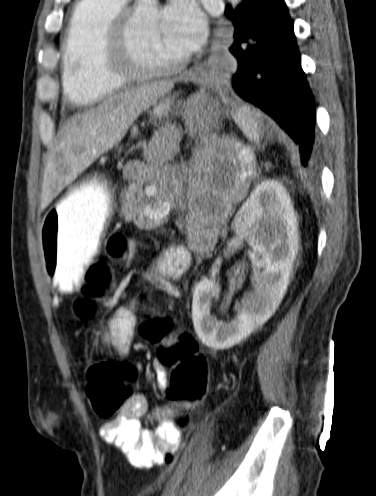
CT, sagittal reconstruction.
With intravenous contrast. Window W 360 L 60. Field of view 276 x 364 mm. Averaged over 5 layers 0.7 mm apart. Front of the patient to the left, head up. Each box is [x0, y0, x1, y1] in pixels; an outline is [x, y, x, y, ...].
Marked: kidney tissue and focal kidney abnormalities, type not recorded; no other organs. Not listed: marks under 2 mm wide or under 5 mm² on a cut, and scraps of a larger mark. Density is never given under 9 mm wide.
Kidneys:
Left kidney tissue: [190, 178, 300, 351].
No focal abnormality is recorded in the left kidney on this cut.